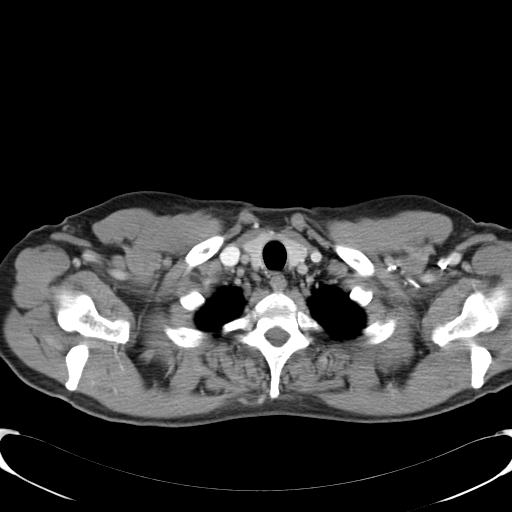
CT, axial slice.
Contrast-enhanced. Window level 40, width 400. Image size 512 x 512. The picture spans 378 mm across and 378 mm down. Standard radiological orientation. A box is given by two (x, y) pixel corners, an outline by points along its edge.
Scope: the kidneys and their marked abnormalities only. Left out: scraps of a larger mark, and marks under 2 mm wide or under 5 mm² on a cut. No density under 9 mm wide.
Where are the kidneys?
No kidney is on this slice, which lies about 28 cm above the level of the kidney.
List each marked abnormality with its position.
None.